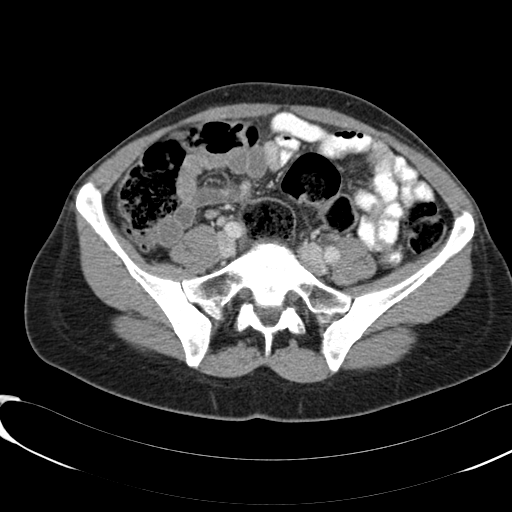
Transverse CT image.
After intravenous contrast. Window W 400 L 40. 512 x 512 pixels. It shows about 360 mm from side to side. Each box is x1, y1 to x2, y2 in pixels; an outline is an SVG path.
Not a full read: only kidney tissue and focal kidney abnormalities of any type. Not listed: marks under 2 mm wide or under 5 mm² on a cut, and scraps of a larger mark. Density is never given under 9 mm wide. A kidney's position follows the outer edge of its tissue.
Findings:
The slice lies below the level of the kidneys, by about 6 cm; no kidney tissue is cut.